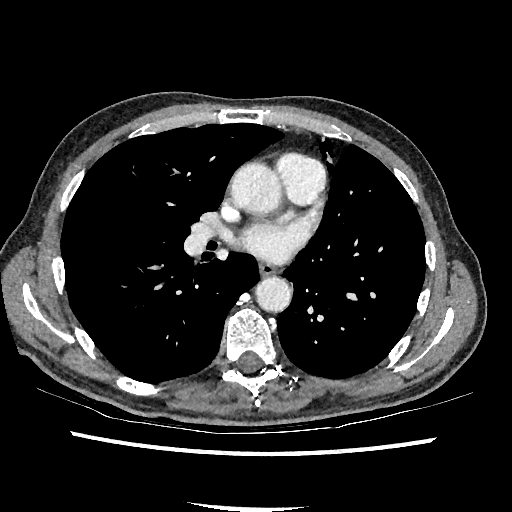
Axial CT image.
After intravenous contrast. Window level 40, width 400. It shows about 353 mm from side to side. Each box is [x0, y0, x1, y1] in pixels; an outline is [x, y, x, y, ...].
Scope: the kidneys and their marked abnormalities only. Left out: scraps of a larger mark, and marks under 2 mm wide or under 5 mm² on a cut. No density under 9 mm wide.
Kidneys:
This slice is roughly 11 cm above the level of the kidneys and shows no kidney.